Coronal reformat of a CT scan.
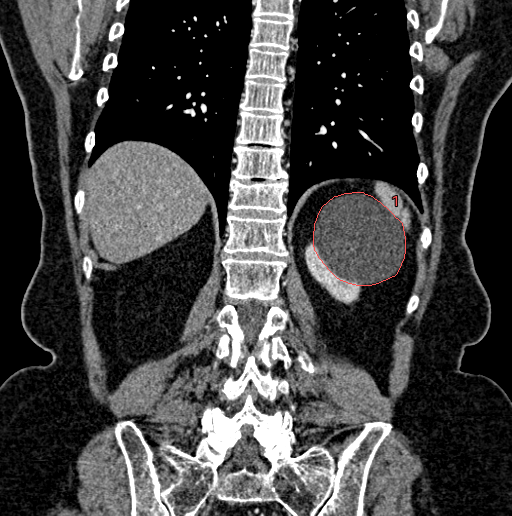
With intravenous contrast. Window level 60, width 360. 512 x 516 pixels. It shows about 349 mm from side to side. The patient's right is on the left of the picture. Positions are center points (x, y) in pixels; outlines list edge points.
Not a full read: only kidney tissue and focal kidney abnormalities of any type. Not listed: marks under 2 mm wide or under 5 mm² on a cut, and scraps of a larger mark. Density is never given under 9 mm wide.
No right kidney on this image. Left kidney tissue: outline (314, 238) (316, 249) (321, 258) (337, 276) (354, 283) (362, 284) (361, 293) (356, 301) (345, 303) (335, 299) (330, 294) (329, 291) (312, 275) (307, 264) (307, 250).
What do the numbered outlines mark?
1. The left kidney has a focal lesion of 6.7 x 5.7 cm, about 10 HU inside, close to water in density.